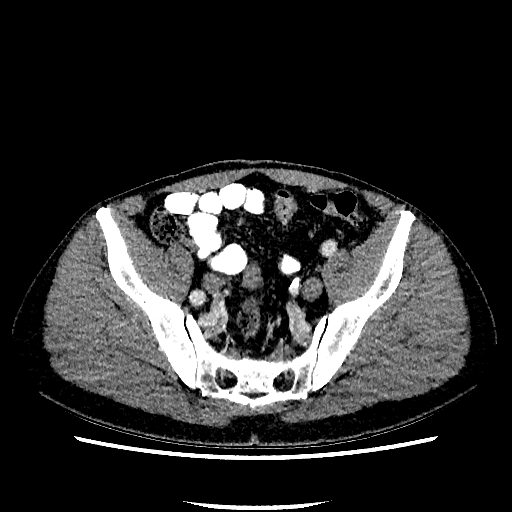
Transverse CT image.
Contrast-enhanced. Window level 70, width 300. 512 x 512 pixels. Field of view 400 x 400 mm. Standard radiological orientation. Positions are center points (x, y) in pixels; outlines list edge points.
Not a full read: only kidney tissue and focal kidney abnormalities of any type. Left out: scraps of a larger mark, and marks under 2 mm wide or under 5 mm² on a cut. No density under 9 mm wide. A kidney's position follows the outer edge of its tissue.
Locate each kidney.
The slice lies below the level of the kidneys, by roughly 12 cm; no kidney tissue is cut.
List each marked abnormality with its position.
None.